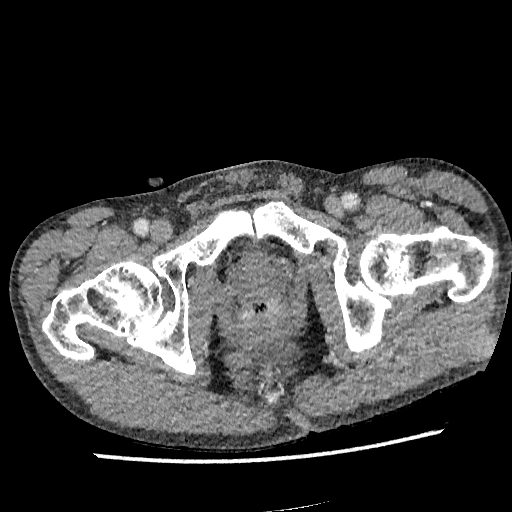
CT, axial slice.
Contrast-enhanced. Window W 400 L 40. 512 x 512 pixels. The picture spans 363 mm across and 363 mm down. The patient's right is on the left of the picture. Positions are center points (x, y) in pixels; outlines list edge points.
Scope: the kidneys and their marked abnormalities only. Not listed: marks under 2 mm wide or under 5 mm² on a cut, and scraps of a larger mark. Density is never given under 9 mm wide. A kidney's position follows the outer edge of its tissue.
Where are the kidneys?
This slice is about 16 cm below the level of the kidneys and shows no kidney.
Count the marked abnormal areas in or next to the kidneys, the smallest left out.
None.